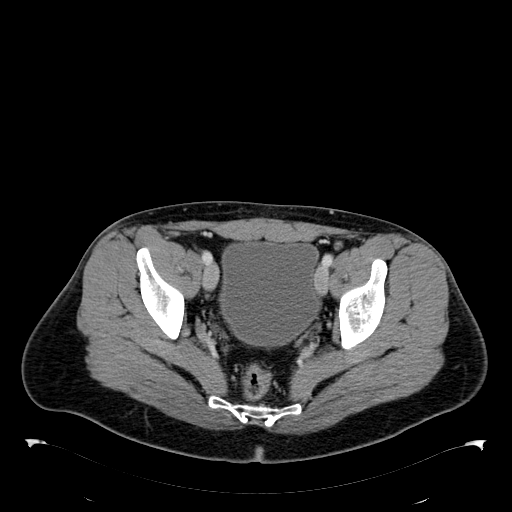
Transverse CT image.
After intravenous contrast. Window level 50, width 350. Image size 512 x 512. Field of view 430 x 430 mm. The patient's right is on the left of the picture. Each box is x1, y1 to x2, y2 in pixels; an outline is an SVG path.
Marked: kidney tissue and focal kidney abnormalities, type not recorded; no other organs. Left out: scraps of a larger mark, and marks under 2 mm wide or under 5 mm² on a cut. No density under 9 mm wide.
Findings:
The slice lies below the level of the kidneys, by roughly 16 cm; no kidney tissue is cut.